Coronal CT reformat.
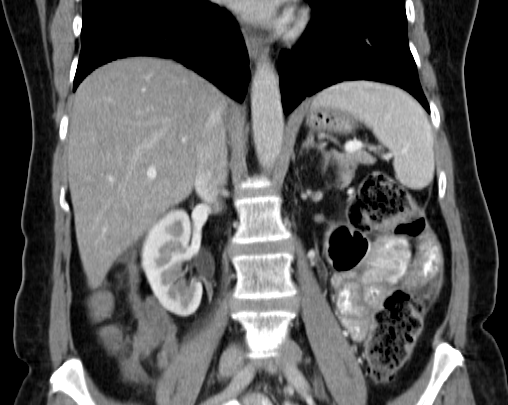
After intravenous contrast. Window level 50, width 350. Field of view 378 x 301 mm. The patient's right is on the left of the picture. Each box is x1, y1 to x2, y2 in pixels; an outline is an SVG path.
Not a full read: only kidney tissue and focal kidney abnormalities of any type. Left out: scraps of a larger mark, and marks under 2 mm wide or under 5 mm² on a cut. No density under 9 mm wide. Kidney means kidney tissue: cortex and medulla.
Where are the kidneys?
The right renal parenchyma is at x1=140 y1=208 x2=205 y2=320. No left kidney on this image.
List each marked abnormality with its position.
No focal abnormality is marked in the right kidney on this image.